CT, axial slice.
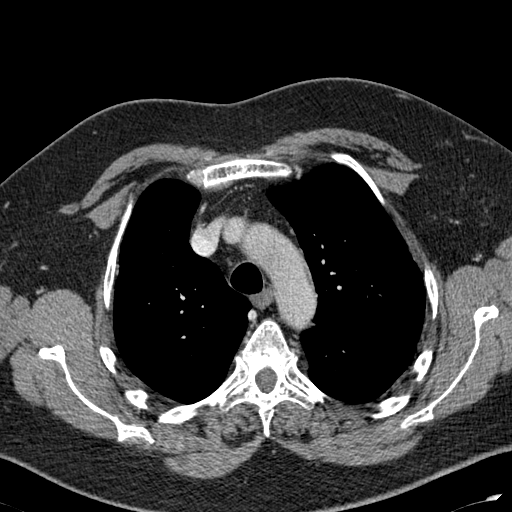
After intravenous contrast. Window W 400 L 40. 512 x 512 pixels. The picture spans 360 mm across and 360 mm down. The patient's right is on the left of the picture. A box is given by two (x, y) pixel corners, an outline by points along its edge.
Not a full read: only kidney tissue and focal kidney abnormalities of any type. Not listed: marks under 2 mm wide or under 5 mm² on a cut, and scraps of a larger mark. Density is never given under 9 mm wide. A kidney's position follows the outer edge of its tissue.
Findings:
The slice lies above the level of the kidneys, by about 21 cm; no kidney tissue is cut.